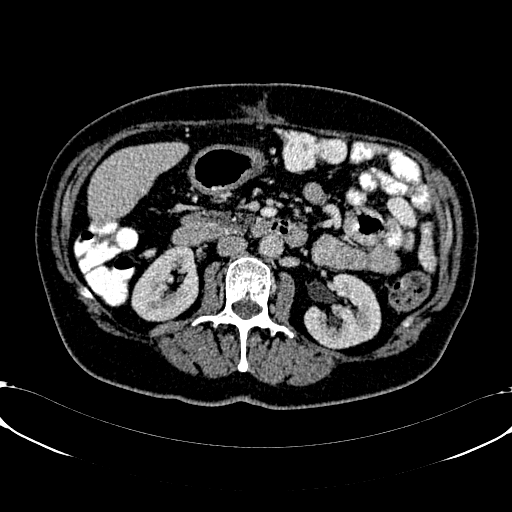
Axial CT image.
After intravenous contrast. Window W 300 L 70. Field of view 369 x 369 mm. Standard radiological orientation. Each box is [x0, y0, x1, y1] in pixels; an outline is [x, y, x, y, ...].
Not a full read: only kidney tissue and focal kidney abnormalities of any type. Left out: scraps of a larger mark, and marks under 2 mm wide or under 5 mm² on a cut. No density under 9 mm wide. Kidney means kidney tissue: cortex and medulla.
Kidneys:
Right kidney tissue: [130, 244, 201, 323]. Left kidney [303, 272, 383, 351], at the level of its middle third.
No focal abnormality is marked in the right kidney on this image.